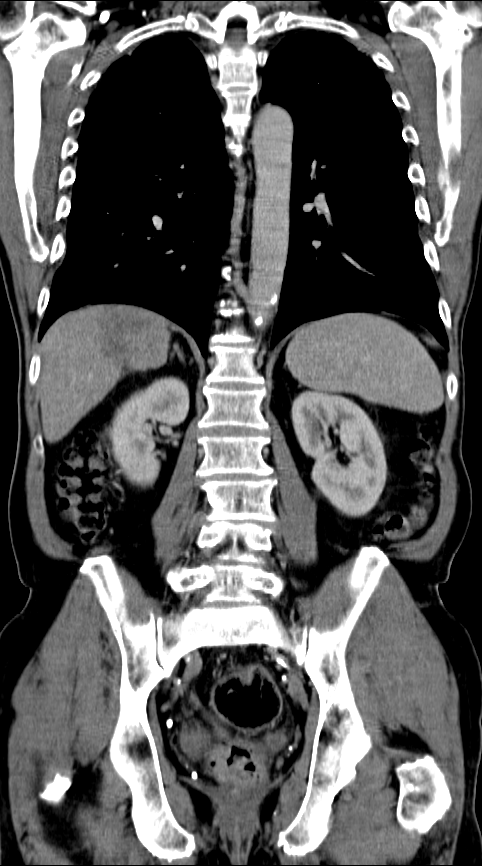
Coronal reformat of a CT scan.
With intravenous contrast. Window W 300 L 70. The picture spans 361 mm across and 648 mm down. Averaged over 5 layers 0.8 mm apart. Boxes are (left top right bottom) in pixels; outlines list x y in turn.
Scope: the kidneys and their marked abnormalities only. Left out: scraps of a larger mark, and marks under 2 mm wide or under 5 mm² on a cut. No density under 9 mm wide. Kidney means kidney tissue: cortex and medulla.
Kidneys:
The right renal parenchyma is at (108 376 191 487). Left kidney (289 389 388 519).
No focal abnormality is recorded in either kidney on this cut.